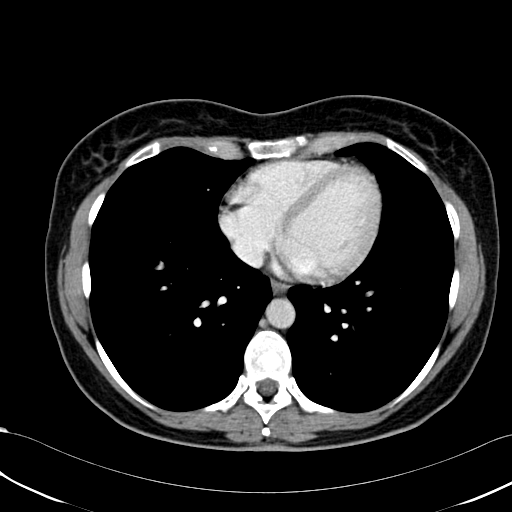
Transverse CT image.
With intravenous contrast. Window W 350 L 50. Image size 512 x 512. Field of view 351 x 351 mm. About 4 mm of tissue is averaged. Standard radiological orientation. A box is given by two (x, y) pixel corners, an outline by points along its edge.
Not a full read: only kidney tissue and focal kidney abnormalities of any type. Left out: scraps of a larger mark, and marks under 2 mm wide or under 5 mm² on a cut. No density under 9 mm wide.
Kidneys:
This slice is about 7 cm above the level of the kidneys and shows no kidney.